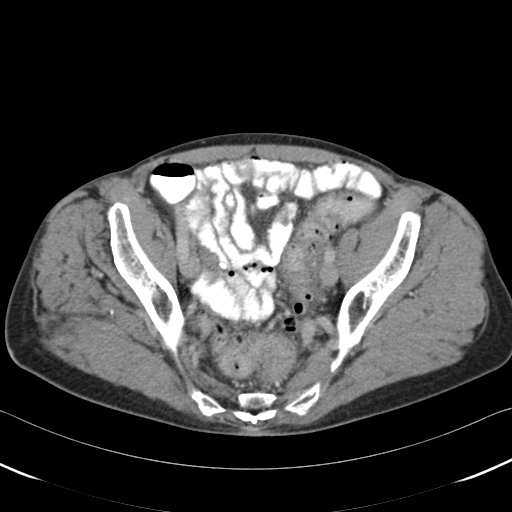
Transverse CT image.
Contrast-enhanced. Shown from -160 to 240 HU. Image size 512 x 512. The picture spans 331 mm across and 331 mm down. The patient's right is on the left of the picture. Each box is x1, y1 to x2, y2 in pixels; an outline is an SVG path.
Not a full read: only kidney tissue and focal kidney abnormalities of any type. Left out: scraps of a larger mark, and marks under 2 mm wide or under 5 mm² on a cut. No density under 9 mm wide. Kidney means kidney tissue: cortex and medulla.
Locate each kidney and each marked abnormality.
This slice is about 6 cm below the level of the kidneys and shows no kidney.